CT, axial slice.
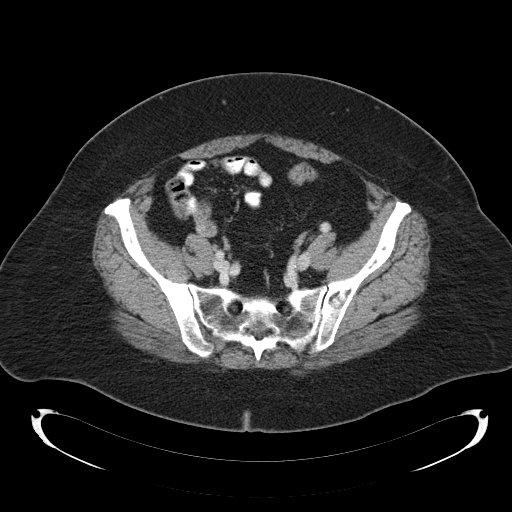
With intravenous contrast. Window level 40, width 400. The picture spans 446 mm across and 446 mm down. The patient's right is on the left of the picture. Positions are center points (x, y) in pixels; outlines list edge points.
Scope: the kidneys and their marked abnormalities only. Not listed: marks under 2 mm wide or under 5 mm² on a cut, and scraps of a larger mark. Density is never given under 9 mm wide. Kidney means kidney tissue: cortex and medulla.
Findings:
The slice lies below the level of the kidneys, by about 8 cm; no kidney tissue is cut.